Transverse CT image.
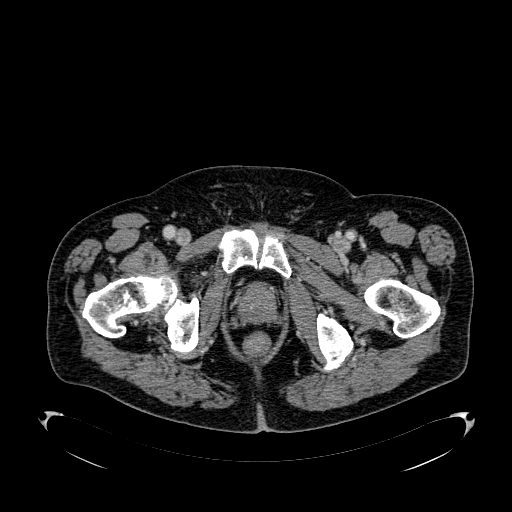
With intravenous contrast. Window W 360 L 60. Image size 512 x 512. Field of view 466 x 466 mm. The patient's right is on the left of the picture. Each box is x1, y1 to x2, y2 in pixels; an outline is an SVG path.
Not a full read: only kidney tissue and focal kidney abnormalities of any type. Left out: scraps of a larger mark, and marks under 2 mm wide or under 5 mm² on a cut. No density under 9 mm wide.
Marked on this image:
The slice lies below the level of the kidneys, by about 23 cm; no kidney tissue is cut.